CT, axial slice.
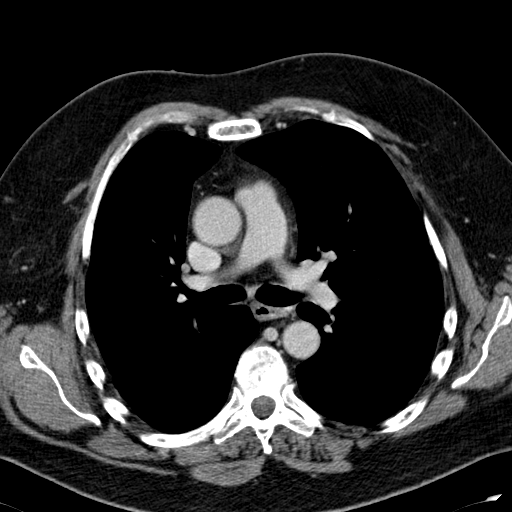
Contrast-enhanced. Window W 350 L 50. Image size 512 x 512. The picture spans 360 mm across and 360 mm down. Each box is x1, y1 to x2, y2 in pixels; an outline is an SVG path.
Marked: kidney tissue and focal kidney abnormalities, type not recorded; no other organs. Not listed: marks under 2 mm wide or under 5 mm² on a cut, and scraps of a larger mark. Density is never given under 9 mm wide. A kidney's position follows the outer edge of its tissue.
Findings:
The slice lies above the level of the kidneys, by about 16 cm; no kidney tissue is cut.